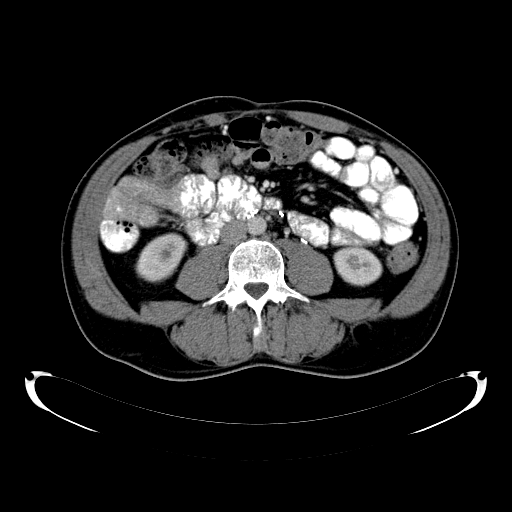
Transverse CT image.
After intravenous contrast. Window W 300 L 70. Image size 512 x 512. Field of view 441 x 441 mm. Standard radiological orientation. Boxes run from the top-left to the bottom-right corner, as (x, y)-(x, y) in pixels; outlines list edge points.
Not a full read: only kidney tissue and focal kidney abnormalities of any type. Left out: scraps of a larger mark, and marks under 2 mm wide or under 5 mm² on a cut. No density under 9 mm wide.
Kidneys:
The right renal parenchyma is at (135, 231)-(188, 284); the slice crosses its lower third. Left kidney (332, 246)-(384, 288), cut through its lower third.
No focal abnormality is marked in either kidney on this image.